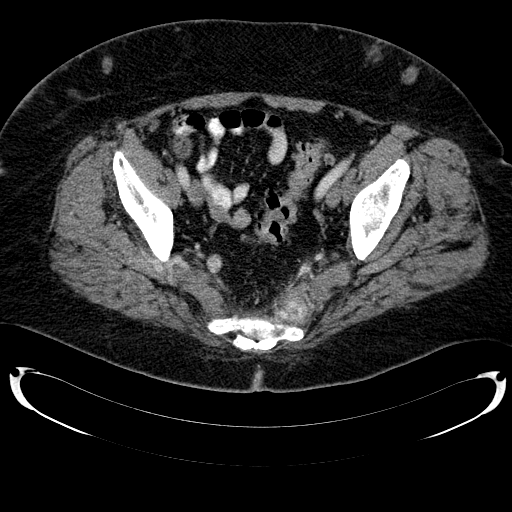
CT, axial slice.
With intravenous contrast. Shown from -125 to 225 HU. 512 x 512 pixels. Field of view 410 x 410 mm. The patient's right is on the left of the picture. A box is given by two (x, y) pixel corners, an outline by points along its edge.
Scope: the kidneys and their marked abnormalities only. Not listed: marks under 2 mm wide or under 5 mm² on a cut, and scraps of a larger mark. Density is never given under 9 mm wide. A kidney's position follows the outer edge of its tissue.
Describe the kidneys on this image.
No kidney is on this slice, which lies about 11 cm below the level of the kidney.